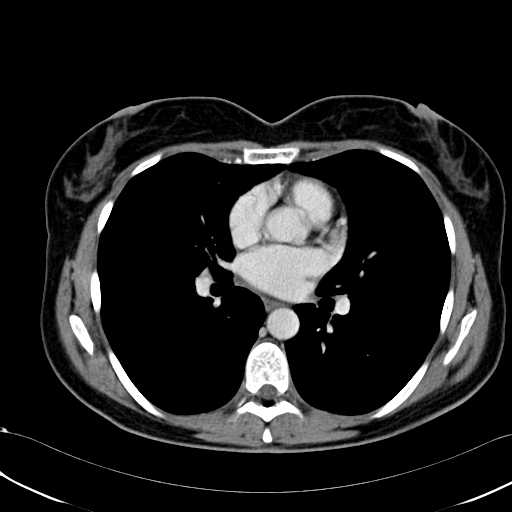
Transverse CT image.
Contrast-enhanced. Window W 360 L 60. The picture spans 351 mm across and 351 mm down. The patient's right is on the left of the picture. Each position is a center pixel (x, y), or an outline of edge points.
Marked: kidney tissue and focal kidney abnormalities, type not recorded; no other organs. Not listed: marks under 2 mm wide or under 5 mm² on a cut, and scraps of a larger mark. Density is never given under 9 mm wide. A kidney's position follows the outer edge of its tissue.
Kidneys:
The slice lies above the level of the kidneys, by about 11 cm; no kidney tissue is cut.